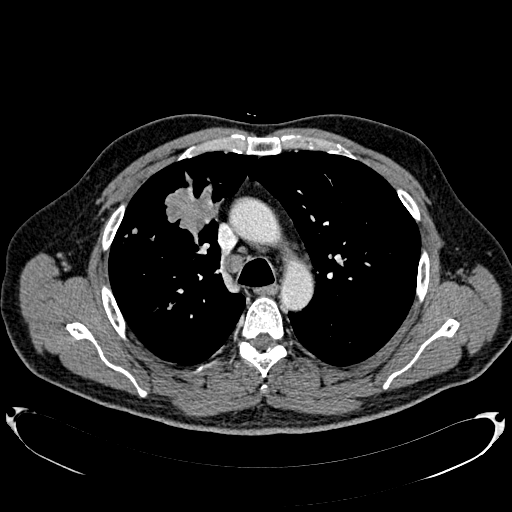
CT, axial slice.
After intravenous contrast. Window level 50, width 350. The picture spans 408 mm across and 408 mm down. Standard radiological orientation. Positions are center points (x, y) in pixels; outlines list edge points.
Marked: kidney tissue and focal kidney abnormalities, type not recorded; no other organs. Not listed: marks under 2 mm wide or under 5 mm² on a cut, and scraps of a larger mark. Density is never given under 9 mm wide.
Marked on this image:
This slice is roughly 21 cm above the level of the kidneys and shows no kidney.